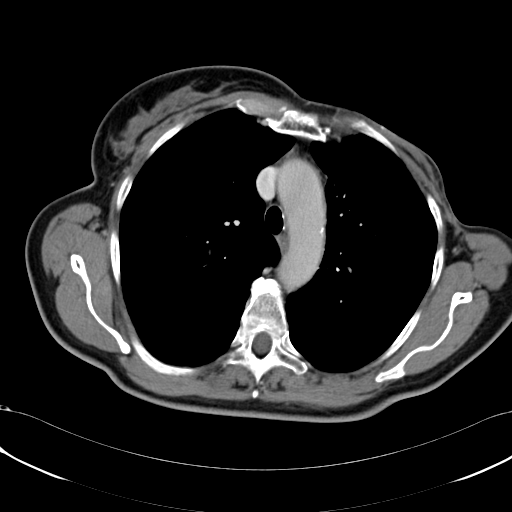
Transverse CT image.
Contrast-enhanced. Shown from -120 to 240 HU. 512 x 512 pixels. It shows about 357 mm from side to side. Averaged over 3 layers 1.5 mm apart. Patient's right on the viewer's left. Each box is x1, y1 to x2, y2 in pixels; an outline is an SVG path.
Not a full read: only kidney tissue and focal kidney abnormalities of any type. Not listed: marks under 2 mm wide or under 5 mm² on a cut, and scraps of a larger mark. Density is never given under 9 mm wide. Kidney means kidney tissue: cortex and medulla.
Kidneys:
No kidney is on this slice, which lies about 21 cm above the level of the kidneys.